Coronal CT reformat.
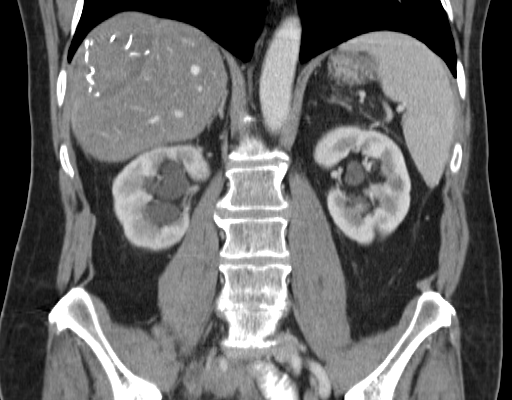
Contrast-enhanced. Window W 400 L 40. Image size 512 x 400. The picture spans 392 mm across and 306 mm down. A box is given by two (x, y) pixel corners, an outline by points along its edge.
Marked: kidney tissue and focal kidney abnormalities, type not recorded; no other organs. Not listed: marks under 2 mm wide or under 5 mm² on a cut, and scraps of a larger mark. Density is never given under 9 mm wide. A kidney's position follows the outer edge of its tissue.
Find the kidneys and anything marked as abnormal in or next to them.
The right renal parenchyma is at (110, 143)-(210, 252). The left renal parenchyma is at (312, 124)-(413, 246).
| Finding and side | Description | Size on this cut | Attenuation | Position |
|---|---|---|---|---|
| lesion, left kidney | lateral part | 12 x 10 mm | mean about 35 HU, darker than the nearby kidney tissue (about 110 HU) | (388, 178)-(405, 193) |
The right kidney shows no marked lesion here.